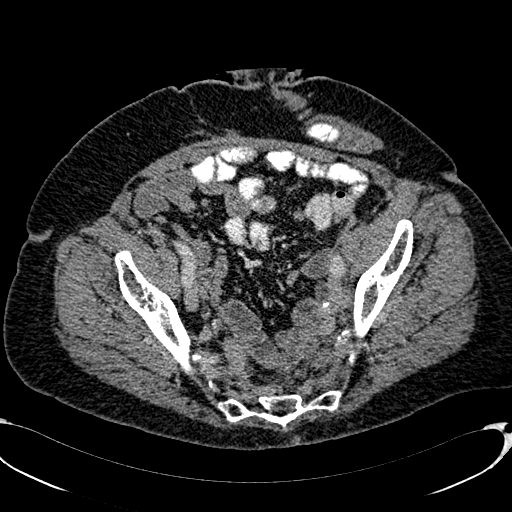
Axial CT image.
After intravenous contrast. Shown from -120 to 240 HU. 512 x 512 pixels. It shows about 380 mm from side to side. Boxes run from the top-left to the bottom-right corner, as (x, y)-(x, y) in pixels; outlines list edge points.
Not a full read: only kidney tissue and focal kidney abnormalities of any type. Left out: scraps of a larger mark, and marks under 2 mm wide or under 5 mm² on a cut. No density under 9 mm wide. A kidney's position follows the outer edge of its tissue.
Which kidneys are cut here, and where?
This slice is roughly 7 cm below the level of the kidneys and shows no kidney.
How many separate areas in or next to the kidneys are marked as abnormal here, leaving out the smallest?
None.